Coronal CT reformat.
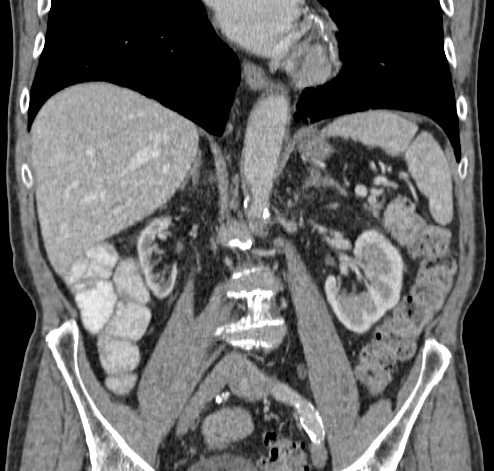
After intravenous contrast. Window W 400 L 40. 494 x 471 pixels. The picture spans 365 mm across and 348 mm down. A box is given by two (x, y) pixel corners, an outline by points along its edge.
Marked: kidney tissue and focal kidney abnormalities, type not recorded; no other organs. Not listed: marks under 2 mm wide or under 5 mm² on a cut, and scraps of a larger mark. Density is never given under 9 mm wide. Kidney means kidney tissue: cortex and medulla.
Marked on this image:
Right kidney tissue: outline (159, 217) (164, 217) (172, 222) (163, 232) (157, 232) (157, 235) (155, 237) (154, 253) (157, 273) (160, 279) (165, 280) (168, 278) (172, 266) (174, 264) (177, 265) (176, 284) (172, 292) (165, 299) (158, 299) (150, 290) (148, 282) (142, 274) (137, 248) (137, 244) (140, 242) (140, 236) (142, 232) (148, 226) (148, 224). Left kidney tissue: outline (364, 230) (377, 230) (395, 246) (403, 260) (403, 278) (399, 302) (390, 311) (387, 311) (383, 317) (369, 329) (369, 331) (362, 335) (357, 335) (350, 331) (339, 321) (333, 311) (333, 308) (327, 300) (325, 286) (326, 281) (331, 274) (338, 279) (342, 293) (348, 297) (360, 295) (367, 291) (367, 280) (365, 278) (363, 269) (365, 267) (365, 265) (361, 260) (358, 260) (354, 257) (354, 248) (356, 246) (357, 238).
The left kidney shows no marked abnormality here.